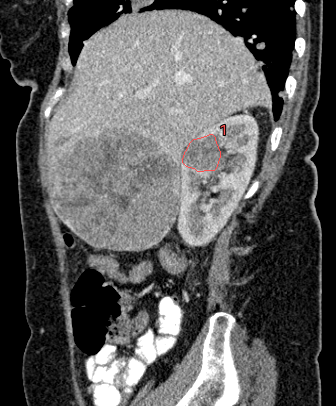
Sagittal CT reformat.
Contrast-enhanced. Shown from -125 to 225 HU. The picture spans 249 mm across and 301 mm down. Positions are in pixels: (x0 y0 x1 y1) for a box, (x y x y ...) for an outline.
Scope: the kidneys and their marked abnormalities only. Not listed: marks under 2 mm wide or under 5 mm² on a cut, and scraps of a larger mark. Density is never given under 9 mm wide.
Right kidney tissue: outline (244 113 247 113 256 121 257 128 259 130 254 173 242 196 238 207 229 219 228 223 214 238 214 240 205 246 189 247 183 242 178 228 179 211 181 206 182 165 184 163 189 166 195 167 198 170 213 169 216 166 219 156 219 152 213 137 210 136 199 141 194 141 194 138 209 127 212 127 226 120 229 117 234 117).
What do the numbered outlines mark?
1. The right kidney has an abnormality of 29 mm, anterior part, about 60 HU inside.